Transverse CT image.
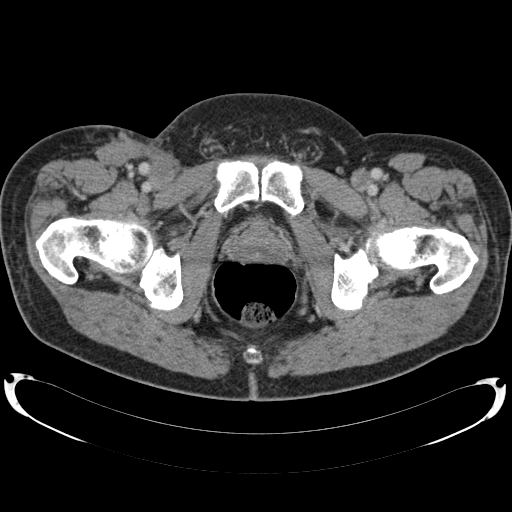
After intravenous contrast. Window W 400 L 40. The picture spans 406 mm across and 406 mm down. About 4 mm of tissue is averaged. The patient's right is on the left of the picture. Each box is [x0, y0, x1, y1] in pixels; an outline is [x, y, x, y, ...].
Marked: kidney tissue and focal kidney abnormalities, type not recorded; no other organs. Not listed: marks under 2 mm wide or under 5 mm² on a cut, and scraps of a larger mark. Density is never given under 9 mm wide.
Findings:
No kidney is on this slice, which lies roughly 20 cm below the level of the kidneys.